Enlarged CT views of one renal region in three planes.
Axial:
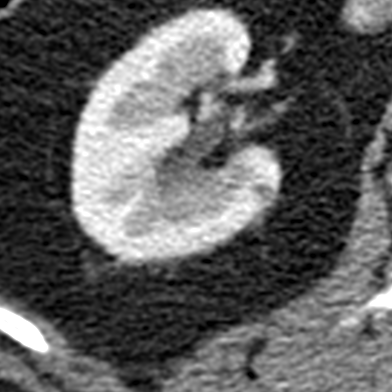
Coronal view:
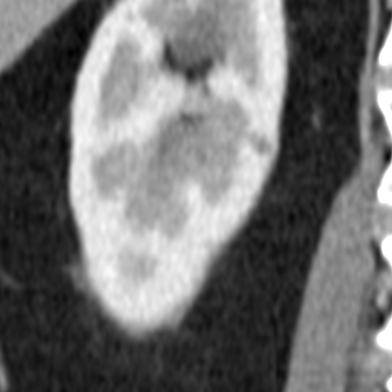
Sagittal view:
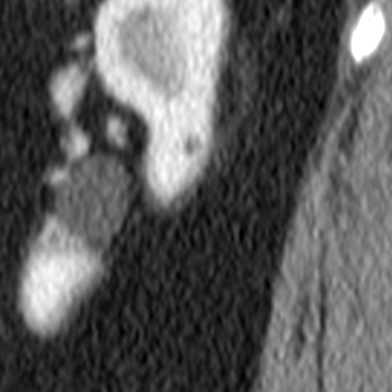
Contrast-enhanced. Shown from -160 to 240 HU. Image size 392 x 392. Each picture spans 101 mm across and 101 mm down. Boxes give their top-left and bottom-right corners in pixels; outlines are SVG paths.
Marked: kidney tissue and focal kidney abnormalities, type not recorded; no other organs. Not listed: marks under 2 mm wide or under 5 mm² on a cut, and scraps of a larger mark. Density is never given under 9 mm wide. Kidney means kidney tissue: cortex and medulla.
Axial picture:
Right kidney tissue: outline M198 11L227 12L232 20H238L244 26L245 36L250 38V48L245 51L244 60L238 72H221L218 80L200 84L192 95H186L183 101L178 103V110L187 118V133L183 144L176 145L167 152L161 166L165 170L176 173L188 167L197 170H217L225 167L240 150L255 147L258 150H266L270 156L276 159L279 184L273 189L266 182H255L253 188L256 197L264 203L262 212L249 225H244L237 234L220 240L218 245L208 246L198 251H181L177 257H163L160 260H121L116 252L106 251L98 245L94 238L86 233L82 221L78 222L77 216L71 210V146L74 137L80 130L83 113L86 105L91 102L97 82L102 80L106 73L128 54L130 49L137 48L144 38L159 31L167 23L182 20L184 15L194 14Z; the slice crosses its middle third.
- 7 x 5 mm abnormality of the right kidney, medial part, outline M254 182H267L276 191H278L276 196V199L272 205H266L264 203L260 202L256 198V193L253 189V183Z.
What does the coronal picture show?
Right kidney tissue: outline M120 0H284L287 27V87L279 121L278 141L275 145L259 135L255 139V147L259 152L274 156L271 170L248 217L208 267L204 279L193 296L172 322L149 333H135L120 323L106 309L95 293L87 277L80 223L74 213L68 193V174L71 168V105L85 59L94 46L98 29L105 23L106 17L114 12Z (partly outside the picture).
- The right kidney has an abnormality of 7 x 4 mm, medial middle third, outline M254 134H261L267 138L273 144L275 152L273 154H260L258 153L255 150L254 147Z.
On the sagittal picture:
Right kidney tissue: in two parts, outline M43 244H49L57 249L88 251L95 256V275L89 286L80 294L55 327L47 330L39 329L28 317L23 300V282L27 268L33 254Z and outline M110 0H224V42L220 53V65L213 99V137L201 169L192 182L176 196L159 195L151 182V140L147 123L134 110L122 106L96 72L95 22Z (partly outside the picture).
Abnormality of the right kidney, middle third, 6 x 5 mm, outline M189 134H194L198 136L202 139L203 142V147L194 155H186L184 153L182 146L186 137Z.
Axial x1=251 y1=180 x2=280 y2=207, coronal x1=252 y1=132 x2=277 y2=156 and sagittal x1=180 y1=132 x2=205 y2=157 show the same abnormality: right kidney, medial middle third, 6 x 6 x 5 mm (transverse x AP x craniocaudal).